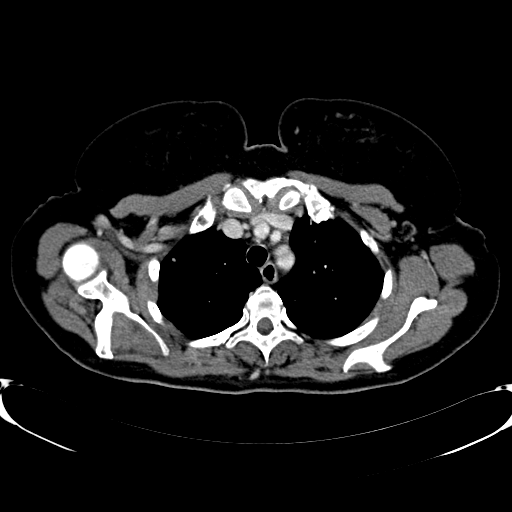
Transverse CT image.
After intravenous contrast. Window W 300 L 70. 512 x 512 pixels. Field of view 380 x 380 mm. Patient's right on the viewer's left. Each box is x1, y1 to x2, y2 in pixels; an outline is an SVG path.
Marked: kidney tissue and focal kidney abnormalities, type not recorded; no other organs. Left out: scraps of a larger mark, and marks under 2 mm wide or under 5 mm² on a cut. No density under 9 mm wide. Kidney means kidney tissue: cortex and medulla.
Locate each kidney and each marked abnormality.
The slice lies above the level of the kidneys, by roughly 16 cm; no kidney tissue is cut.